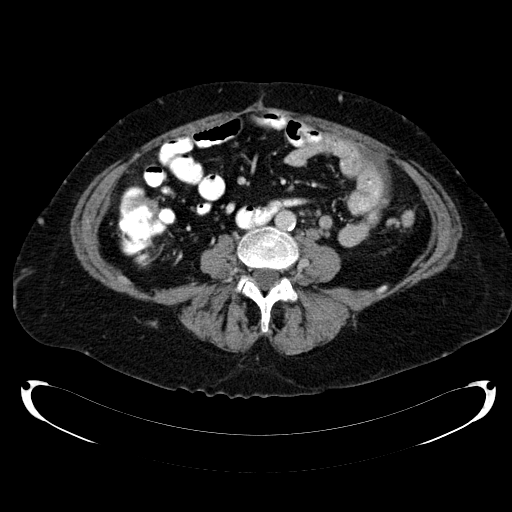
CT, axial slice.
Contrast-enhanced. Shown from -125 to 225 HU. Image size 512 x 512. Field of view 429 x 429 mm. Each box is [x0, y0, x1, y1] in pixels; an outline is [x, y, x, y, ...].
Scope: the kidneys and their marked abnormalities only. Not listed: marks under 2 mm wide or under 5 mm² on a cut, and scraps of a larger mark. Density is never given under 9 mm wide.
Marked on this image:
The slice lies below the level of the kidney, by less than 3 cm; no kidney tissue is cut.